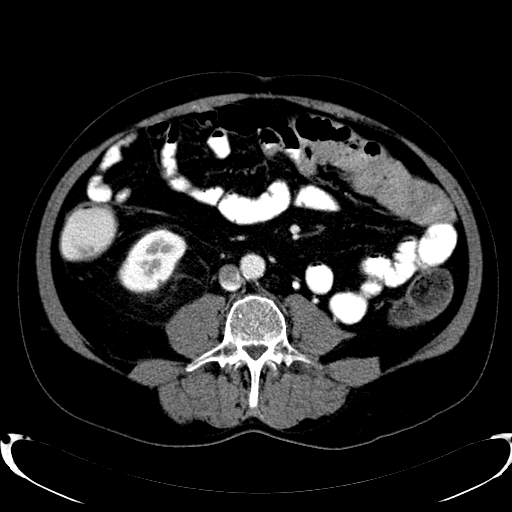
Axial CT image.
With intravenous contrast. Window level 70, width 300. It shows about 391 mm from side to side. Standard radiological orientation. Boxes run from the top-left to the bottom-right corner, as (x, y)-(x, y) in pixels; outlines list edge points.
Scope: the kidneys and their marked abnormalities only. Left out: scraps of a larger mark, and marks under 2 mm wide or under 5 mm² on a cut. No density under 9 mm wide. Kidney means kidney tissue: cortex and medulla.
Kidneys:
Right kidney (118, 228)-(188, 294), cut through its lower third. The left kidney is not seen on this cut.
Right renal focal lesion, at (156, 278)-(163, 285); smaller than 5 mm in this plane.